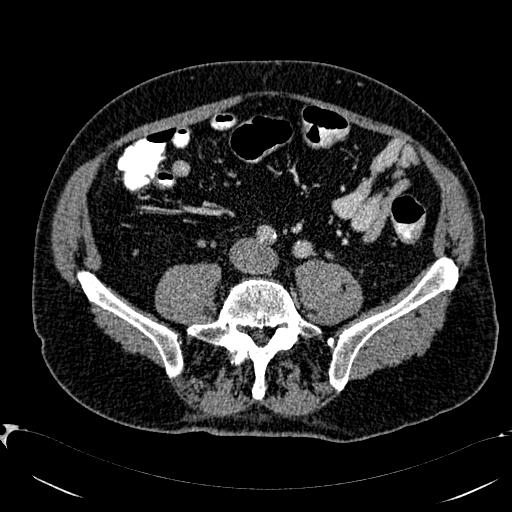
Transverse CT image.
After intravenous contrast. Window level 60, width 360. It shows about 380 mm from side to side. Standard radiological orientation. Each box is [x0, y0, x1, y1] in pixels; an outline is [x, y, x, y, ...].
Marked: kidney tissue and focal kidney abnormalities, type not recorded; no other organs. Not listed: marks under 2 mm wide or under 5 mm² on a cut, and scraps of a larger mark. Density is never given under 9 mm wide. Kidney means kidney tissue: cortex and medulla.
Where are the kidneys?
The slice lies below the level of the kidney, by roughly 5 cm; no kidney tissue is cut.
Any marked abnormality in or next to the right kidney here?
No.
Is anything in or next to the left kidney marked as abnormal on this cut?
No.